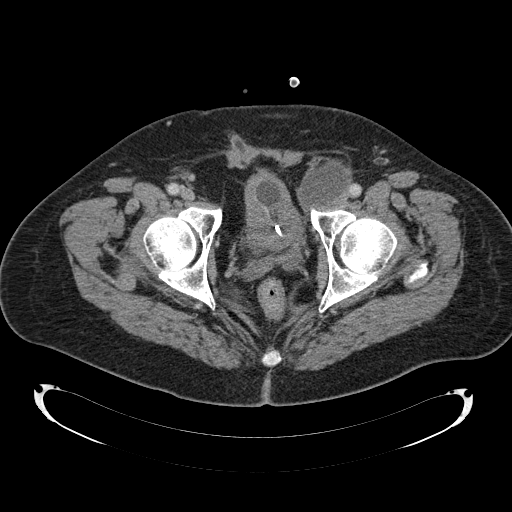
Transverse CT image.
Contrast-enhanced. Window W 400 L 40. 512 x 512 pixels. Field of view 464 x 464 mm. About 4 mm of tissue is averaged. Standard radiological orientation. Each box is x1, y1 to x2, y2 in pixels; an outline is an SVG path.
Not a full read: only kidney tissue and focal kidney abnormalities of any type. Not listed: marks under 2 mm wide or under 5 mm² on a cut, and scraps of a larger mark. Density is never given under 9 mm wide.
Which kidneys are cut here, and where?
This slice is roughly 18 cm below the level of the kidneys and shows no kidney.
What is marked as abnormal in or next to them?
None.